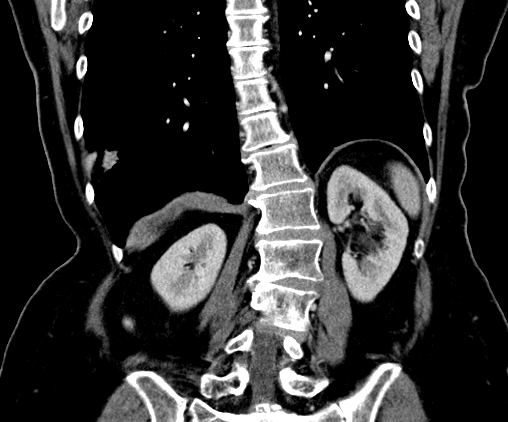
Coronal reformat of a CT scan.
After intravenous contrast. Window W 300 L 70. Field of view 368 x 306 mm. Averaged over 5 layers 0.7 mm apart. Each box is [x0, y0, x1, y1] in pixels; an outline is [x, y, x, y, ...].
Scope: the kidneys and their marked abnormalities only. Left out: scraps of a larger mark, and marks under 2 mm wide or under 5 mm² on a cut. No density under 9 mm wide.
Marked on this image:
Right kidney tissue: [149, 221, 229, 314]. The left renal parenchyma is at [325, 164, 411, 304].
No focal lesion is recorded in the right kidney on this cut.